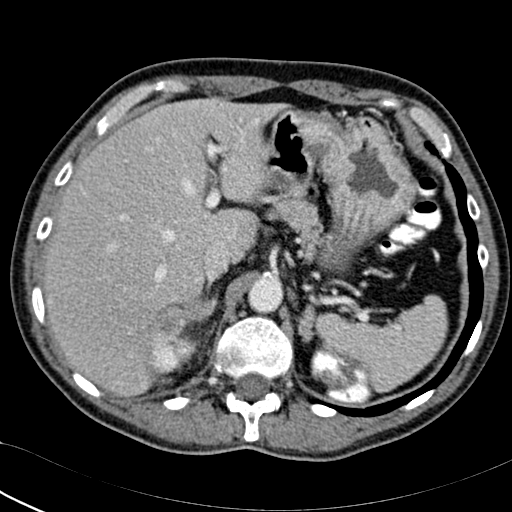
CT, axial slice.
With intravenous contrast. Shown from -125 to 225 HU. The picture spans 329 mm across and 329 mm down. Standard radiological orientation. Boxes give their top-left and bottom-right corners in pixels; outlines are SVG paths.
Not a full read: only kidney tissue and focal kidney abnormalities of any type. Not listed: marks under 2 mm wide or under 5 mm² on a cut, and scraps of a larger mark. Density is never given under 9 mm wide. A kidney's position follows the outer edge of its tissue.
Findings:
Right kidney tissue: outline M176 312L183 313L185 315V321L183 323L185 327L184 331L179 334L178 337L180 340L189 343L192 351L179 364L173 368L163 370L159 369L155 365V335L160 327L164 330L172 331L178 325L179 321L175 316Z, cut through its upper pole. The left kidney is not seen on this cut.
Focal lesion of the right kidney, at x1=160 y1=315 x2=176 y2=328; only its edge is cut here.